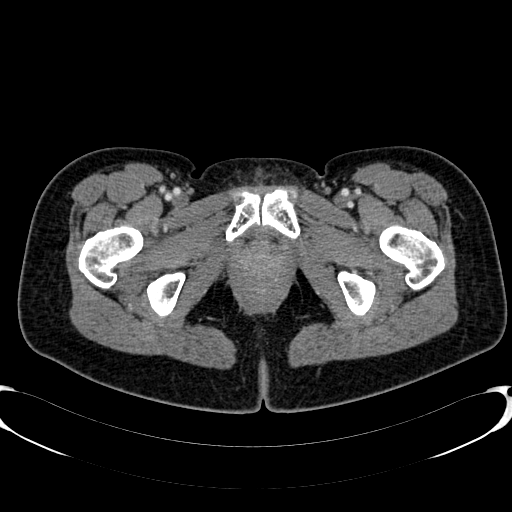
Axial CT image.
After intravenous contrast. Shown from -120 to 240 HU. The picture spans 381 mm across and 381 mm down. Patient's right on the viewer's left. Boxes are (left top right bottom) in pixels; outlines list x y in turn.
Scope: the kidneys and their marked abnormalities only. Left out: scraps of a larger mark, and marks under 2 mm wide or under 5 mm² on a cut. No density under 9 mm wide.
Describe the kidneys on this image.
No kidney is on this slice, which lies roughly 18 cm below the level of the kidneys.